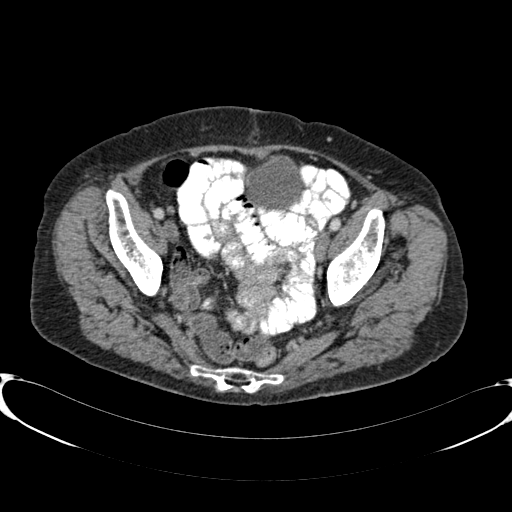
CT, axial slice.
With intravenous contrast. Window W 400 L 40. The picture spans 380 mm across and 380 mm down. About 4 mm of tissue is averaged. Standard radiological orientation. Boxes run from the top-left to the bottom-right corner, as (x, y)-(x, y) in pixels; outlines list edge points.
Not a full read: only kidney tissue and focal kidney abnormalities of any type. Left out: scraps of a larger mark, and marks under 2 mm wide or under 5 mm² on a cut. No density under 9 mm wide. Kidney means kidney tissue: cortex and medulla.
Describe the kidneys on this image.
This slice is roughly 8 cm below the level of the kidney and shows no kidney.